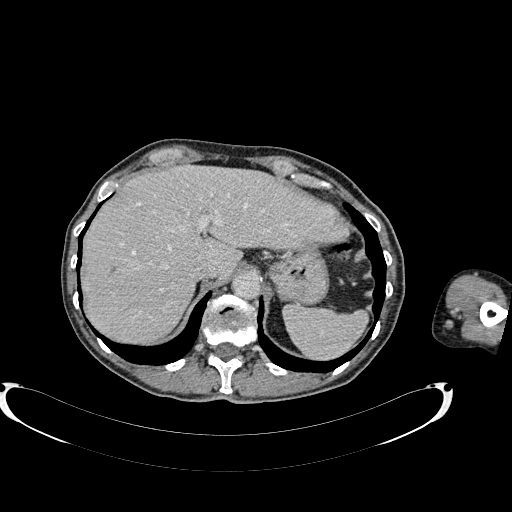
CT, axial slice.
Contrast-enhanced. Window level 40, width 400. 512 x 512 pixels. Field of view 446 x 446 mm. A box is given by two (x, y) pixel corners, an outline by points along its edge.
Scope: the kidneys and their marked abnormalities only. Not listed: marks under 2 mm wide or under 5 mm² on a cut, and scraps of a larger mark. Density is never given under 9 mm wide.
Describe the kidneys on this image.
No kidney is on this slice, which lies less than 3 cm above the level of the kidneys.